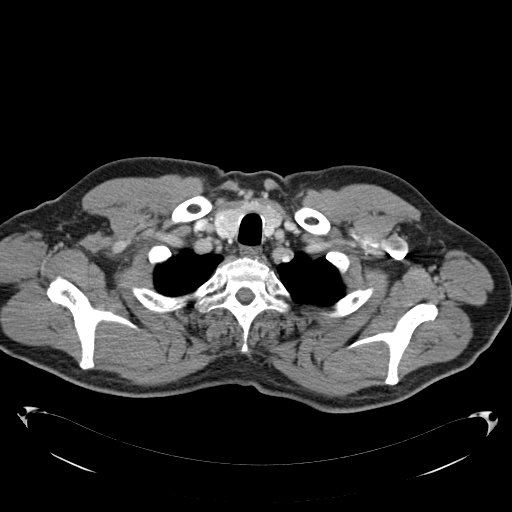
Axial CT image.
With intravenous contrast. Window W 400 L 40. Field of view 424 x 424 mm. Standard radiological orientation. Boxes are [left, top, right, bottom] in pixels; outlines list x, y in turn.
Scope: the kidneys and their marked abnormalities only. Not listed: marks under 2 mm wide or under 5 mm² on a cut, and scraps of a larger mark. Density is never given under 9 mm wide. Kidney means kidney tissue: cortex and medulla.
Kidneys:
No kidney is on this slice, which lies roughly 26 cm above the level of the kidney.